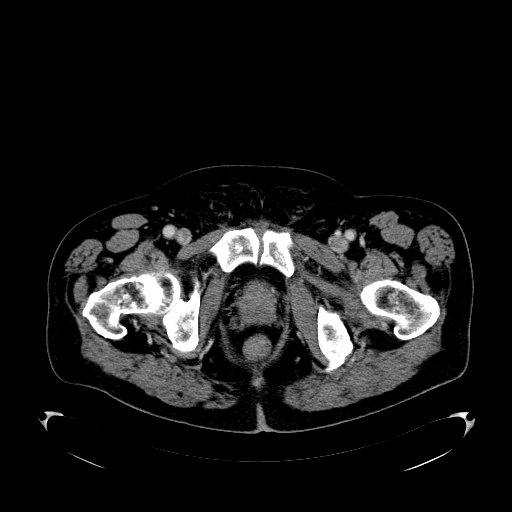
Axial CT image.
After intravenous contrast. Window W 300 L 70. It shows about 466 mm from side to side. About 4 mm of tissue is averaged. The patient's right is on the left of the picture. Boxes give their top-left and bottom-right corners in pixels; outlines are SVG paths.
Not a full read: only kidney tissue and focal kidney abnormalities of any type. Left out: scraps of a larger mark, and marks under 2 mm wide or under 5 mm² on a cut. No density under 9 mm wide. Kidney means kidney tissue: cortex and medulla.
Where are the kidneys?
This slice is roughly 23 cm below the level of the kidneys and shows no kidney.
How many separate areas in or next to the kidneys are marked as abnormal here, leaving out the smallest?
None.